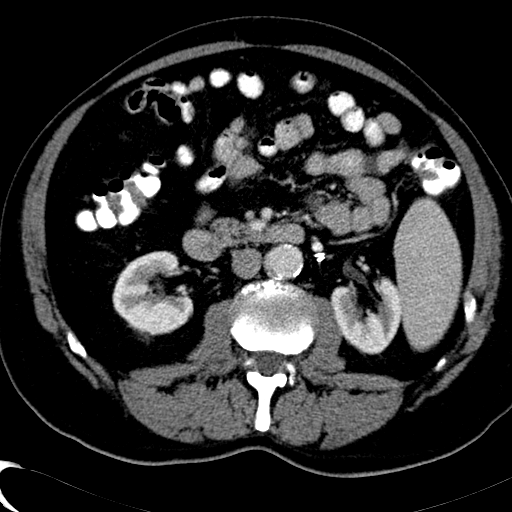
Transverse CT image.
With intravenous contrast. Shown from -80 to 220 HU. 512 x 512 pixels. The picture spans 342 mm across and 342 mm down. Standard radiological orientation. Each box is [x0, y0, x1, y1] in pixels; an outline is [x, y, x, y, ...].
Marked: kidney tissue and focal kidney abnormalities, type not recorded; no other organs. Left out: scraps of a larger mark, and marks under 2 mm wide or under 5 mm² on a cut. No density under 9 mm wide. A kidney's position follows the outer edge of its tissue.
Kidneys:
Right kidney tissue: outline [157, 251, 168, 251, 169, 253, 172, 253, 177, 257, 178, 268, 177, 271, 172, 273, 159, 273, 157, 277, 150, 281, 148, 285, 151, 287, 151, 292, 153, 293, 153, 296, 187, 296, 192, 301, 193, 310, 190, 316, 187, 318, 186, 322, 180, 328, 176, 329, 175, 331, 169, 332, 168, 334, 151, 335, 147, 334, 146, 332, 136, 331, 132, 326, 130, 326, 130, 324, 125, 319, 123, 319, 120, 316, 120, 314, 115, 310, 112, 296, 114, 295, 115, 284, 117, 283, 118, 277, 120, 276, 121, 272, 127, 267, 127, 265, 131, 263, 133, 260, 138, 259, 139, 257, 149, 255, 150, 252], cut through its middle third. Left kidney tissue: outline [383, 278, 391, 281, 397, 290, 401, 307, 401, 320, 391, 342, 384, 349, 381, 350, 379, 352, 380, 353, 369, 354, 354, 347, 345, 339, 336, 319, 333, 305, 331, 302, 331, 294, 338, 286, 347, 286, 347, 288, 353, 293, 356, 298, 358, 309, 365, 317, 368, 314, 367, 312, 371, 313, 375, 311, 378, 307, 380, 301, 379, 288]; the slice crosses its middle third.
The right kidney shows no marked lesion here.